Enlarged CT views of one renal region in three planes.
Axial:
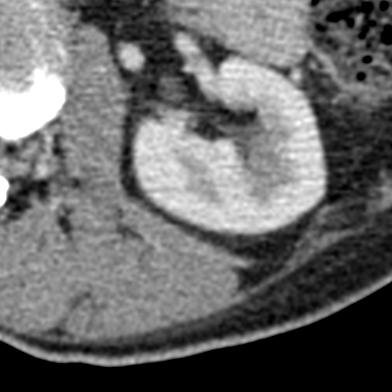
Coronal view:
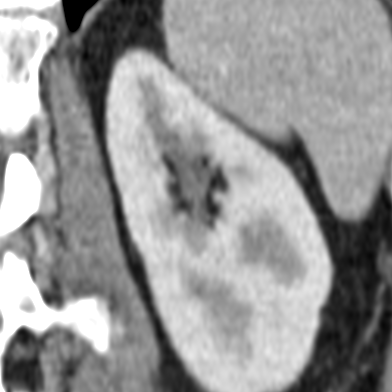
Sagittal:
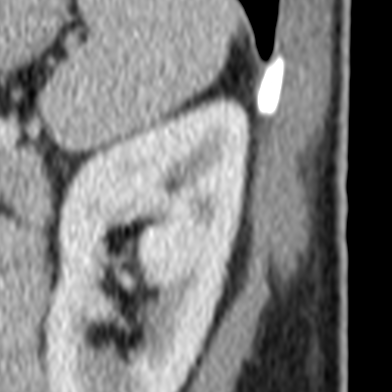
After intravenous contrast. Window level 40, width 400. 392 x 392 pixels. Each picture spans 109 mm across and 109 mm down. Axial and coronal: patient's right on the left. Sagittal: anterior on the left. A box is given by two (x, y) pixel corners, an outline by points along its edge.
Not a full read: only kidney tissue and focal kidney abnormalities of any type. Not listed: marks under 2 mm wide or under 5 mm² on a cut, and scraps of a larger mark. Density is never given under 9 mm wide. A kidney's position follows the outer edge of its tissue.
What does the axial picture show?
Left kidney tissue: (131, 55)-(329, 238), cut through its mid portion.
The left kidney shows no marked abnormality here.
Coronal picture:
Left kidney (103, 44)-(335, 391).
No focal abnormality is marked in the left kidney on this image.
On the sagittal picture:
The left renal parenchyma is at (41, 93)-(254, 391) (partly outside the picture).
The left kidney shows no marked abnormality here.